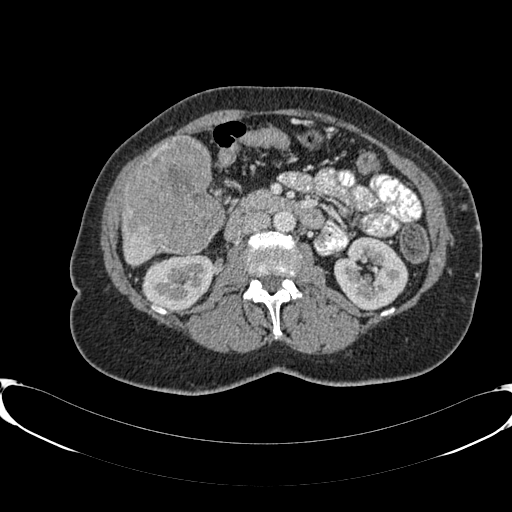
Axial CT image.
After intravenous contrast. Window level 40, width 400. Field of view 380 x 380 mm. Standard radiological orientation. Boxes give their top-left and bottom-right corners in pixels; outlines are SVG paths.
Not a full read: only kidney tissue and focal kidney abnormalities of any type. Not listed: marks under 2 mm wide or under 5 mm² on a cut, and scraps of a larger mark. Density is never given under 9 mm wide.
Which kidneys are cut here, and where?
Right kidney x1=141 y1=254 x2=216 y2=313, at the level of its lower third. Left kidney tissue: x1=332 y1=235 x2=409 y2=312.
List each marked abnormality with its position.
No focal abnormality is recorded in either kidney on this cut.